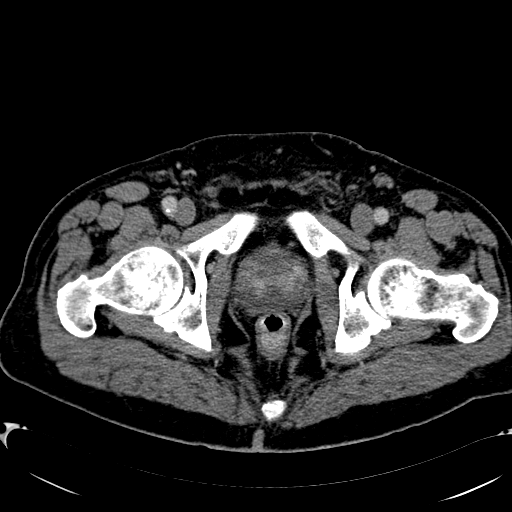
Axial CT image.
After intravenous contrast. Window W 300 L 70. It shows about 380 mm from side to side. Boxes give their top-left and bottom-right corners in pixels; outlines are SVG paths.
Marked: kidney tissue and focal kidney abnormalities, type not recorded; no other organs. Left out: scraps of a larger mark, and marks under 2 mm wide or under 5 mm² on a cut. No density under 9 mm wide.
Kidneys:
The slice lies below the level of the kidney, by about 20 cm; no kidney tissue is cut.